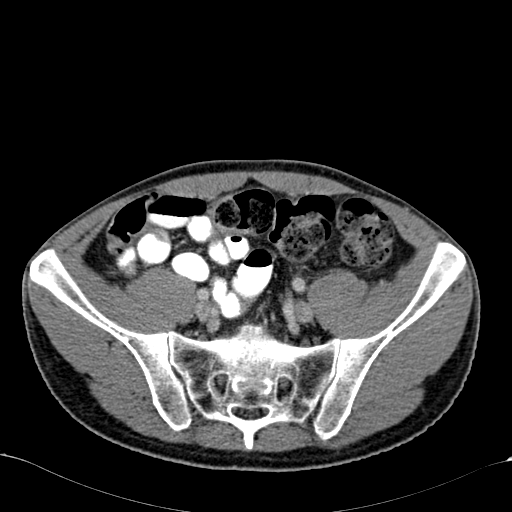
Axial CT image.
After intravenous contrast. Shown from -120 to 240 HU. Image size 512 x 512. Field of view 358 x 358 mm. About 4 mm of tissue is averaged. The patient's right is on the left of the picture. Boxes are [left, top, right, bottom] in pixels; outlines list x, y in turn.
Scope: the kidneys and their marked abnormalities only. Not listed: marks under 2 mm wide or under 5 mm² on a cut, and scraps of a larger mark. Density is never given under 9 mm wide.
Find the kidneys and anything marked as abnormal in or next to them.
This slice is about 8 cm below the level of the kidney and shows no kidney.